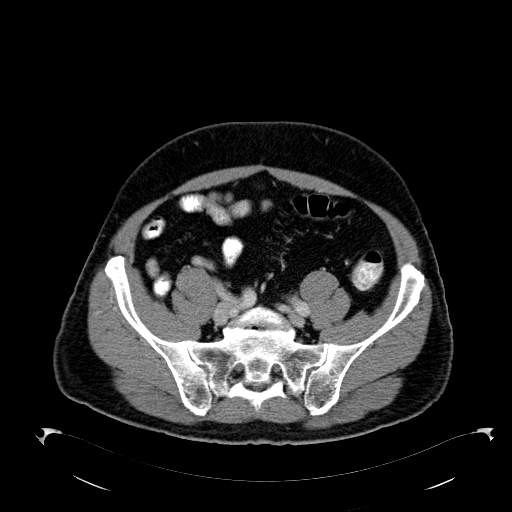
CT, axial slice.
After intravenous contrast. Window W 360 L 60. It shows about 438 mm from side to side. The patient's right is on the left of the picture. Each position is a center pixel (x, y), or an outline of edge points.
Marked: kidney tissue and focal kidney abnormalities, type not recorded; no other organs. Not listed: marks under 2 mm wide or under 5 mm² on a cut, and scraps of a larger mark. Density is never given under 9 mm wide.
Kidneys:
This slice is about 7 cm below the level of the kidneys and shows no kidney.